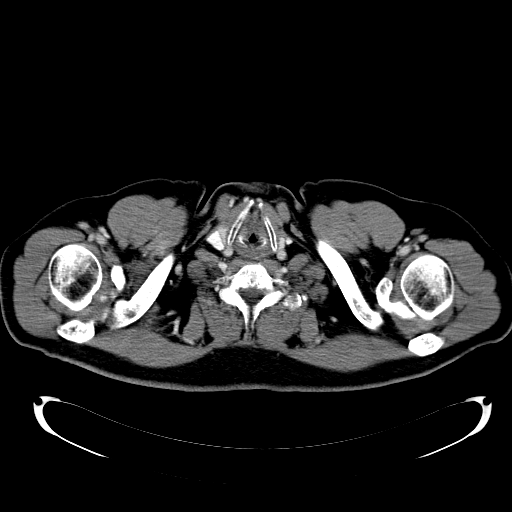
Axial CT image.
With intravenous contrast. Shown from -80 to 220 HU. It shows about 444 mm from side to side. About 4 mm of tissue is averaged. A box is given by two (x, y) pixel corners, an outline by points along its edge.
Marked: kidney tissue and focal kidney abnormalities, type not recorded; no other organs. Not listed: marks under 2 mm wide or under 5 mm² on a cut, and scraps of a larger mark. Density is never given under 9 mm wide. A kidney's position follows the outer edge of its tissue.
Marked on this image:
No kidney is on this slice, which lies about 30 cm above the level of the kidneys.